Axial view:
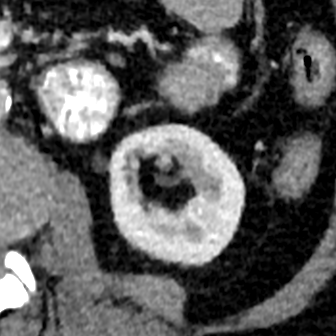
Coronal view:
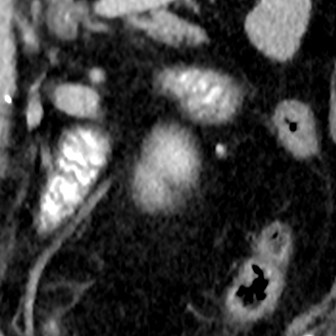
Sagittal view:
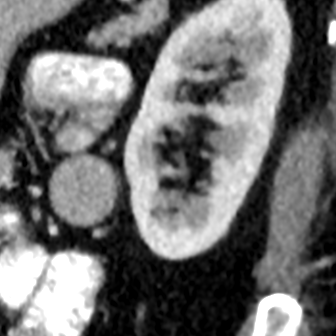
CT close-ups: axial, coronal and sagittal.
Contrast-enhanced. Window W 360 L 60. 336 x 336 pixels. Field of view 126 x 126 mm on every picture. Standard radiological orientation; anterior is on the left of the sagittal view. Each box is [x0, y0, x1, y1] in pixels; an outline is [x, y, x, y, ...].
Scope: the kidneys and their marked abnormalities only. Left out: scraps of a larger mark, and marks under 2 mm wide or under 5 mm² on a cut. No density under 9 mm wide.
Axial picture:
Left kidney [108, 122, 247, 264].
The left kidney shows no marked focal lesion here.
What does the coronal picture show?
Left kidney tissue: [134, 130, 195, 209].
No focal lesion is recorded in the left kidney on this cut.
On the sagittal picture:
The left renal parenchyma is at [122, 0, 295, 263].
No focal abnormality is marked in the left kidney on this image.